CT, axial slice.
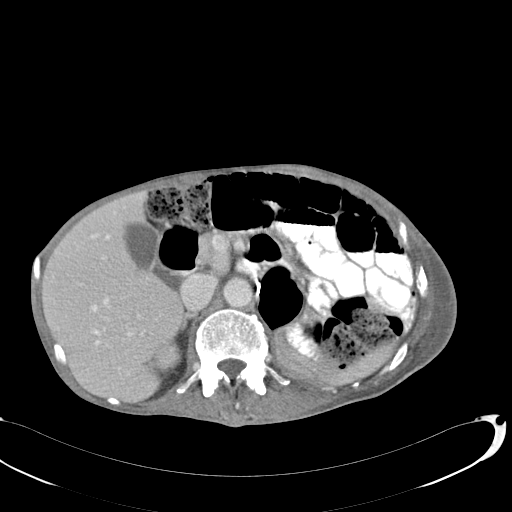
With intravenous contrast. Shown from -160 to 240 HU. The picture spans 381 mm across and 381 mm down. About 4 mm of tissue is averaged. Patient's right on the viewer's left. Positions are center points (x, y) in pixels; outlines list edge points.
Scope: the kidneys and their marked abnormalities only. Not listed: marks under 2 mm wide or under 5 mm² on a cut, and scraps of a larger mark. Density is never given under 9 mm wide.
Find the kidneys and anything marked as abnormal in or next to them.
Right kidney tissue: outline (167, 347) (176, 347) (179, 351) (179, 358) (177, 362) (172, 366) (167, 368) (160, 368) (158, 366) (157, 362) (159, 352) (162, 349), cut through its upper pole. No left kidney on this image.
No focal abnormality is marked in the right kidney on this image.